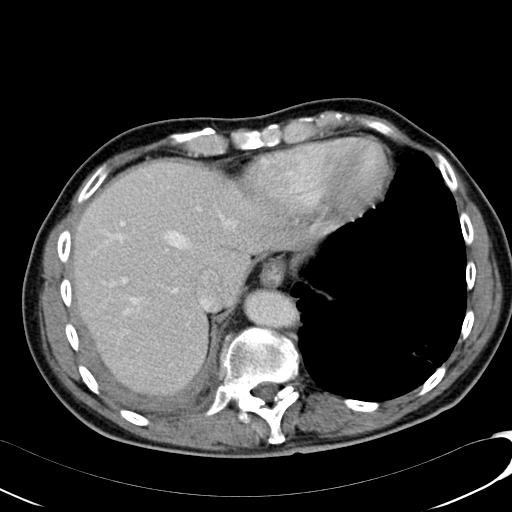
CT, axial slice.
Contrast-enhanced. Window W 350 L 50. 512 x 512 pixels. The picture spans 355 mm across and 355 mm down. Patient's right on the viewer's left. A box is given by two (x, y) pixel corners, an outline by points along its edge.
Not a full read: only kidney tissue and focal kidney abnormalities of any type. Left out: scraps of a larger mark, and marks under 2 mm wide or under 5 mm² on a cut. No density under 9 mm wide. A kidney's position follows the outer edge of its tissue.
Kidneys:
No kidney is on this slice, which lies about 3 cm above the level of the kidneys.